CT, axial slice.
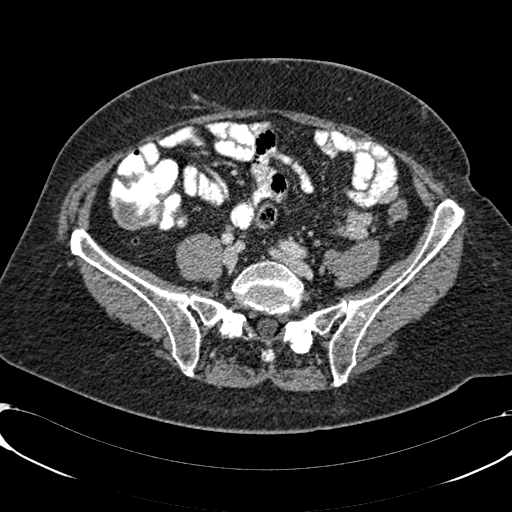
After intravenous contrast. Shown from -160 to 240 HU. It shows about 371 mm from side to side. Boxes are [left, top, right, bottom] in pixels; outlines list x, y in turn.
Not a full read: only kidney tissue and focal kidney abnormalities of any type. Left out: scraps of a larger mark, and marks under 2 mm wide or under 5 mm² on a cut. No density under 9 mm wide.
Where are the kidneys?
This slice is about 5 cm below the level of the kidneys and shows no kidney.
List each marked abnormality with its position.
None.